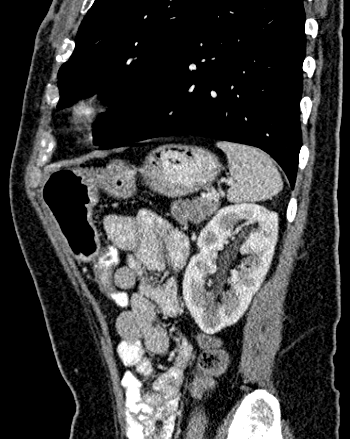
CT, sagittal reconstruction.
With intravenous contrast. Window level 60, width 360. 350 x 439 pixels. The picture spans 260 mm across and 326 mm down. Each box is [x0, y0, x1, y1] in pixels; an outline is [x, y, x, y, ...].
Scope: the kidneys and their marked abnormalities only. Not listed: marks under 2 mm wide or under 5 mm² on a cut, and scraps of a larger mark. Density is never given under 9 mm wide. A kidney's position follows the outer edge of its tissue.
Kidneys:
Left kidney [181, 202, 280, 336].
No focal abnormality is marked in the left kidney on this image.